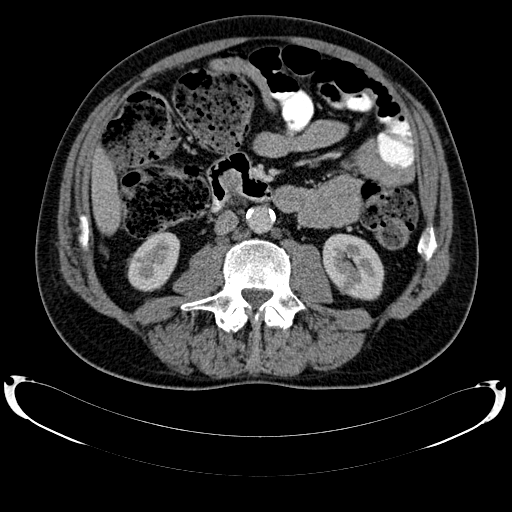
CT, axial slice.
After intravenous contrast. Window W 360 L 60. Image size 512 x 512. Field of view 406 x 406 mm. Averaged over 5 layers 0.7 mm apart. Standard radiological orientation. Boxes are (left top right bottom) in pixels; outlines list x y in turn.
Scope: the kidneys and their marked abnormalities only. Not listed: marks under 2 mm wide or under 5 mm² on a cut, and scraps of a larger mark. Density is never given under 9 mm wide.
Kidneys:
Right kidney (126 230 182 293), at the level of its lower pole. The left renal parenchyma is at (320 232 387 302), cut through its lower pole.
Focal lesion of the right kidney, at (135 256 142 263); smaller than 5 mm in this plane.
The left kidney has a focal lesion of 8 by 5 mm, posterior part, at (340 282 350 294).